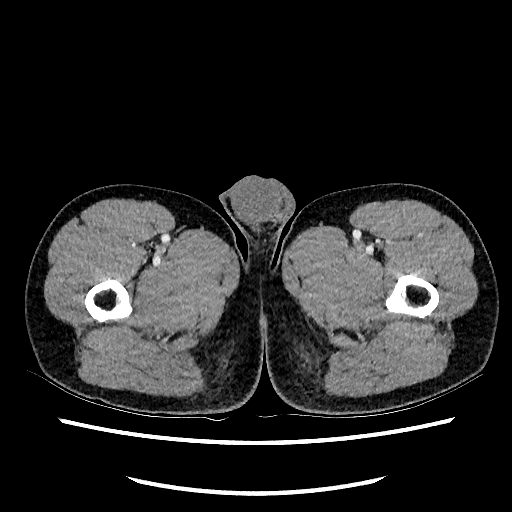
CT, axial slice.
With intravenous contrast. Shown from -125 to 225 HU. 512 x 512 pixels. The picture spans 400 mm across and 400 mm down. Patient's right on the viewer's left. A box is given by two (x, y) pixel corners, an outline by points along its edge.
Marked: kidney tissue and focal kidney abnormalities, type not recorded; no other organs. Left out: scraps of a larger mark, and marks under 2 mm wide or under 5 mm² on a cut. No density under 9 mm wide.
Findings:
The slice lies below the level of the kidneys, by roughly 27 cm; no kidney tissue is cut.